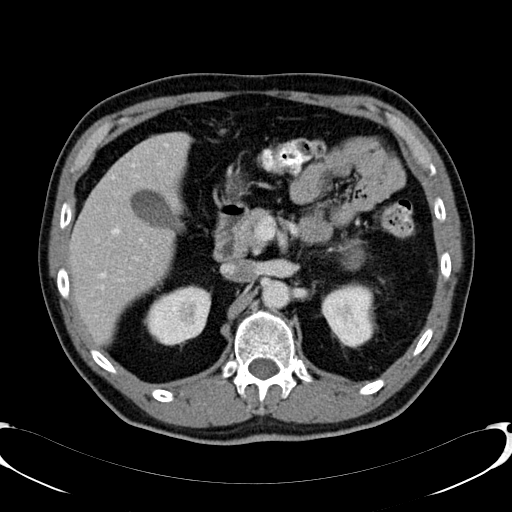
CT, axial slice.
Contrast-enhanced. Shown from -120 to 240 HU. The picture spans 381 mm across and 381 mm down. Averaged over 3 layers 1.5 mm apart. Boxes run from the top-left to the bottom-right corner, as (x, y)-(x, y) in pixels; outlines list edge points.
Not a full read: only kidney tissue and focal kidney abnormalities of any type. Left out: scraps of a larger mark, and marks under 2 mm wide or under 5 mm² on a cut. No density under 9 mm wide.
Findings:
Right kidney tissue: (147, 286)-(213, 348), at the level of its upper pole. The left renal parenchyma is at (321, 284)-(375, 349); the slice crosses its upper pole.
Focal lesion of the left kidney, anterior part, 24 mm, at (337, 239)-(366, 272); separate from the kidney tissue on this cut, joined to it elsewhere; attenuation near 30 HU.
No focal lesion is recorded in the right kidney on this cut.